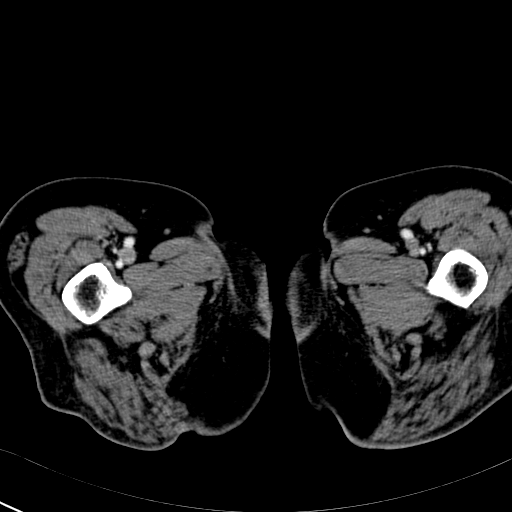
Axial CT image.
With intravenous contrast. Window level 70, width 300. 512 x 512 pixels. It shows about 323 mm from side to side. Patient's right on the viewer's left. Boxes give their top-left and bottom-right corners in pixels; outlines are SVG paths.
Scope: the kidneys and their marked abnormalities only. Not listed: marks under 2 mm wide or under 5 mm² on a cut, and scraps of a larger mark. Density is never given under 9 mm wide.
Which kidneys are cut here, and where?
The slice lies below the level of the kidneys, by about 23 cm; no kidney tissue is cut.
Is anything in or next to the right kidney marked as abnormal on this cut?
No.
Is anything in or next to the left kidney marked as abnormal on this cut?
No.